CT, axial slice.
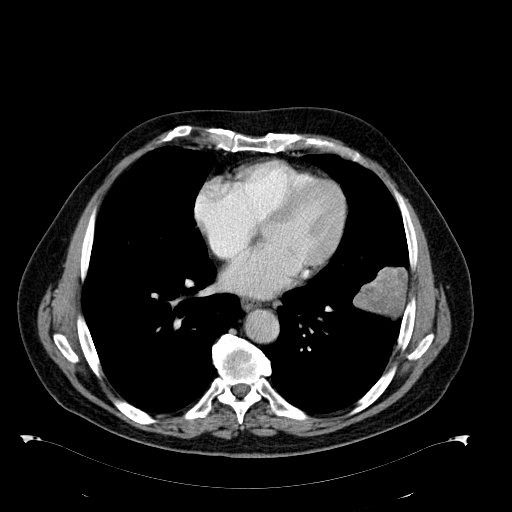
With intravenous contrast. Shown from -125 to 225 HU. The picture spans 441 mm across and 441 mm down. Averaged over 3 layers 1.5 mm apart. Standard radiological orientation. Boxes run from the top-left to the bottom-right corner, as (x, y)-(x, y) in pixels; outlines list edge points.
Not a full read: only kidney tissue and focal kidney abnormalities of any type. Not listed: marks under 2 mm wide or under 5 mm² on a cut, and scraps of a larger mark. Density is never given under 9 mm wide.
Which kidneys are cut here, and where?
The slice lies above the level of the kidneys, by roughly 8 cm; no kidney tissue is cut.
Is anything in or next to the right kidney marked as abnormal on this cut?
No.
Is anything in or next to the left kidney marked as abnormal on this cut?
No.